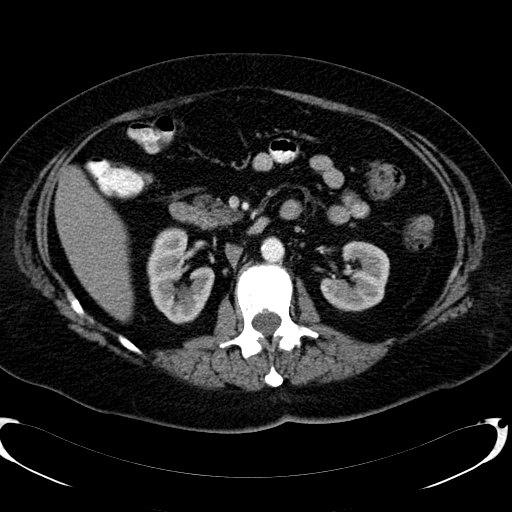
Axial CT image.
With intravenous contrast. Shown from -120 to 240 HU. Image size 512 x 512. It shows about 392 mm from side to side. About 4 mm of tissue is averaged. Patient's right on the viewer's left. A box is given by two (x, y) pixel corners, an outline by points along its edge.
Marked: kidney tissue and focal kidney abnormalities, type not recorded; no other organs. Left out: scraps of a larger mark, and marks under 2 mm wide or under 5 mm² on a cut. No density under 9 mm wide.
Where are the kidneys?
Right kidney tissue: (146, 227)-(217, 324). The left renal parenchyma is at (318, 240)-(391, 312), cut through its interpolar region.
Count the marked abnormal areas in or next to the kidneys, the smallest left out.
None.
No focal abnormality is marked in either kidney on this image.